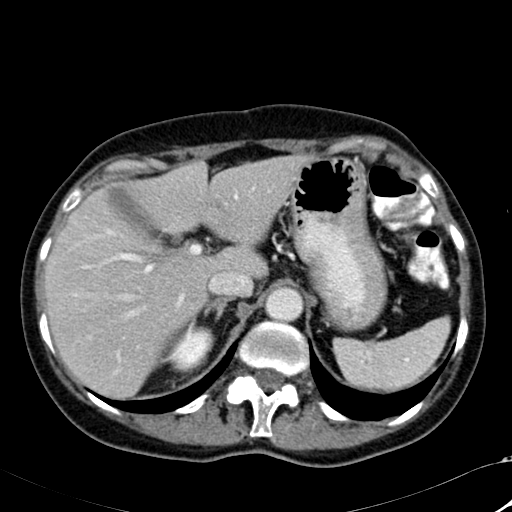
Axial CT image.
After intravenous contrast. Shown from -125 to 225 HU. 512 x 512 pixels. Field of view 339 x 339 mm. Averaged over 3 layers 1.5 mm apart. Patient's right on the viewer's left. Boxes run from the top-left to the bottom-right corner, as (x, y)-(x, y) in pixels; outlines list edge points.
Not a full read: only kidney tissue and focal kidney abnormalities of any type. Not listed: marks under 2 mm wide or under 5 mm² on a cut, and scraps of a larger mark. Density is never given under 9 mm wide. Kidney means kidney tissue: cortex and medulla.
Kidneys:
Right kidney tissue: outline (196, 329) (204, 329) (211, 335) (211, 350) (198, 364) (187, 371) (181, 371) (174, 365) (172, 361) (173, 350) (186, 334); the slice crosses its upper third. The left kidney is not seen on this cut.
No focal abnormality is marked in the right kidney on this image.